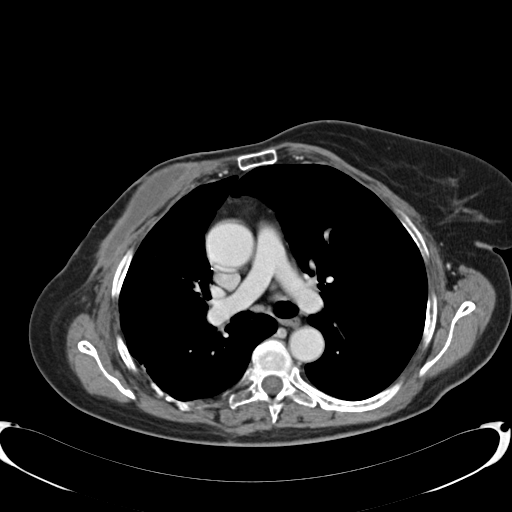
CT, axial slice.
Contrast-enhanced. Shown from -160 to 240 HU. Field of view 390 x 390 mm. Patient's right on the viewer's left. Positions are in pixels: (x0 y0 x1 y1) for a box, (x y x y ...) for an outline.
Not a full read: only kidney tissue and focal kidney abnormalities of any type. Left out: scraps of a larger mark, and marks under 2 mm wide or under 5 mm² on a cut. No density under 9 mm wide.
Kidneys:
The slice lies above the level of the kidney, by about 16 cm; no kidney tissue is cut.